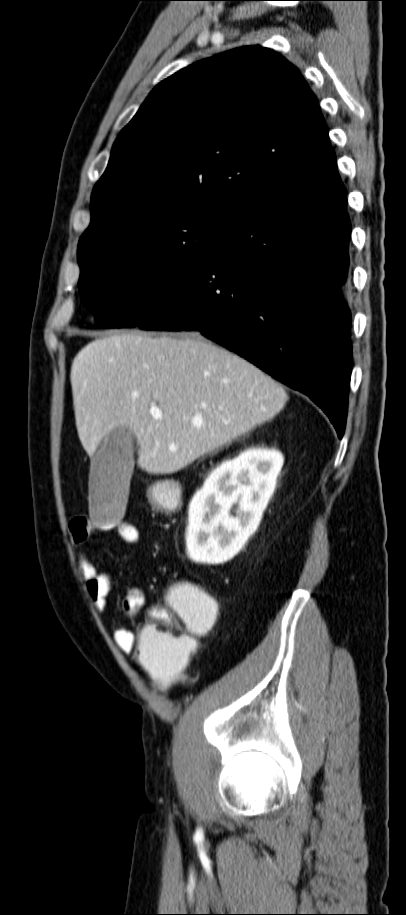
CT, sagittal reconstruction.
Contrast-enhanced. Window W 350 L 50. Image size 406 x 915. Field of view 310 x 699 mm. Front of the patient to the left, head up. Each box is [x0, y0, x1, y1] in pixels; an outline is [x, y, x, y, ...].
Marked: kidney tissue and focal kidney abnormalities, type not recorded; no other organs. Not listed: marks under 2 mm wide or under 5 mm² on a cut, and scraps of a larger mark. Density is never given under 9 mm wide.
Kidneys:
Right kidney [184, 444, 286, 566].
The right kidney shows no marked abnormality here.